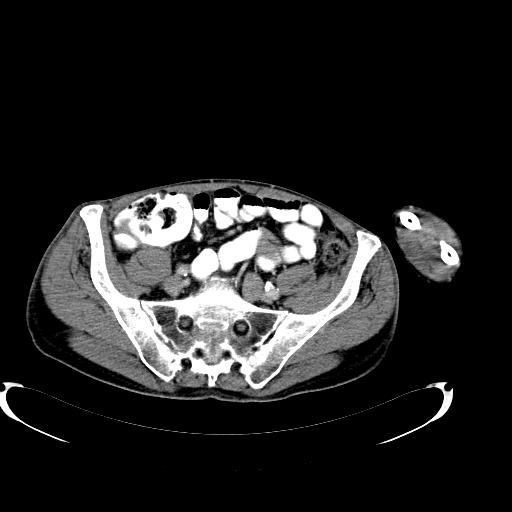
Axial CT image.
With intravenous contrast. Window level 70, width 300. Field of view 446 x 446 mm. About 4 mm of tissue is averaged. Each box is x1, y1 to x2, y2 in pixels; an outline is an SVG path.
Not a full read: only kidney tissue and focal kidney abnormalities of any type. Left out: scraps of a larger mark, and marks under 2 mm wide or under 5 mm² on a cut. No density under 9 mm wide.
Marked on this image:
The slice lies below the level of the kidneys, by roughly 8 cm; no kidney tissue is cut.